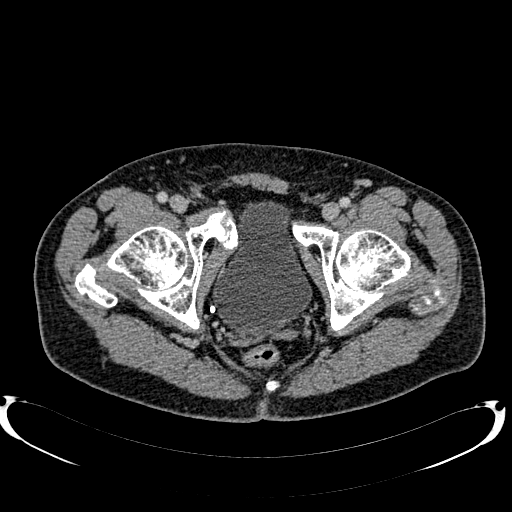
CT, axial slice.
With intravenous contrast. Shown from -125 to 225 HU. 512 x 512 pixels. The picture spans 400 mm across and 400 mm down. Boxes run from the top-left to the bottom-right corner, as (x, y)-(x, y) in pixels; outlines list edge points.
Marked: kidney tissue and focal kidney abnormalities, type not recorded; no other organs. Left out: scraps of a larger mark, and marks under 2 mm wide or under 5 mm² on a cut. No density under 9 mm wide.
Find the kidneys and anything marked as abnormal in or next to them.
This slice is roughly 17 cm below the level of the kidneys and shows no kidney.